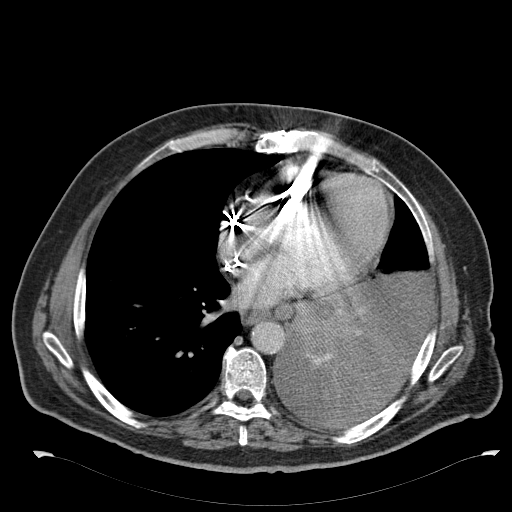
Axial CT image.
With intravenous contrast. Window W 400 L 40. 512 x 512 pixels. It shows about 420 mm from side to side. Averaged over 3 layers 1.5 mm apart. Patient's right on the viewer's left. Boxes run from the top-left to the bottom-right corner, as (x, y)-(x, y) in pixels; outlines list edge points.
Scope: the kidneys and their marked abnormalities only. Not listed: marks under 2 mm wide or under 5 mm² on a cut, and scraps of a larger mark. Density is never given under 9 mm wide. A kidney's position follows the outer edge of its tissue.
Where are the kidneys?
This slice is roughly 12 cm above the level of the kidneys and shows no kidney.
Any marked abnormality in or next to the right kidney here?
No.
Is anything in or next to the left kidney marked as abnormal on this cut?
No.